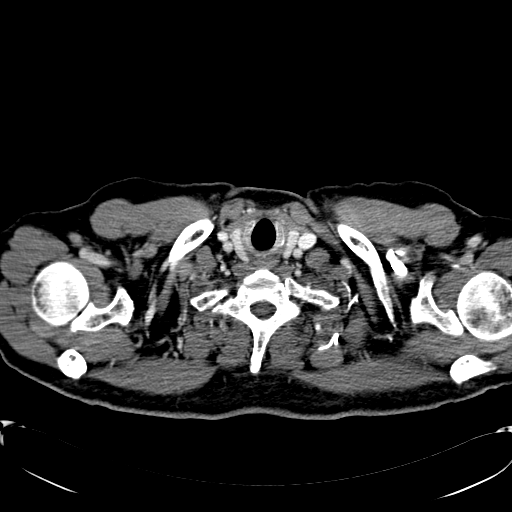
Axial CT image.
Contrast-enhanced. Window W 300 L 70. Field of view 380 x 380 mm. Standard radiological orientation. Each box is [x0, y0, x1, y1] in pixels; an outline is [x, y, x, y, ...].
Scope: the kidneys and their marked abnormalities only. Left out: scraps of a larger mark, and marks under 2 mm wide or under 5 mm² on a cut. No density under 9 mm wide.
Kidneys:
The slice lies above the level of the kidney, by roughly 27 cm; no kidney tissue is cut.